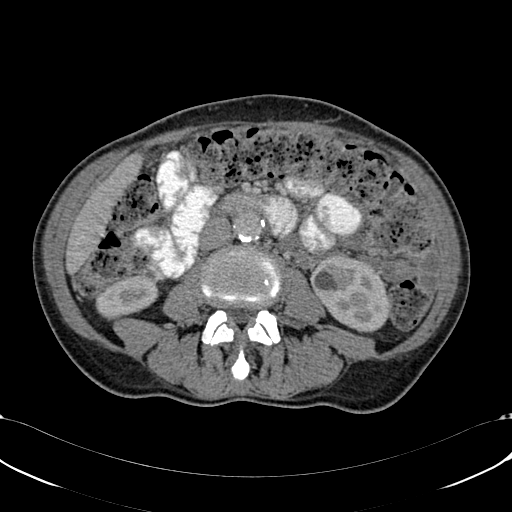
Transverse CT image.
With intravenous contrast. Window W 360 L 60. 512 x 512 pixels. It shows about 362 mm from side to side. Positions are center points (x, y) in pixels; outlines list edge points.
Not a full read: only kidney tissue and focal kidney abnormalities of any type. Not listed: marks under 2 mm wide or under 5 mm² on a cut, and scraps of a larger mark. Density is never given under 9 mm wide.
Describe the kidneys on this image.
Right kidney tissue: outline (130, 276) (145, 276) (152, 280) (158, 286) (158, 295) (155, 302) (137, 313) (128, 314) (117, 318) (103, 318) (96, 310) (96, 299) (98, 295) (113, 284), cut through its lower third. Left kidney tissue: outline (329, 258) (349, 258) (353, 261) (361, 262) (362, 264) (372, 270) (380, 280) (386, 291) (389, 303) (386, 320) (384, 324) (379, 328) (375, 330) (362, 331) (357, 330) (341, 322) (324, 304) (320, 299) (319, 295) (317, 295) (316, 292) (313, 290) (311, 284) (311, 275) (313, 271) (319, 264) (326, 261), at the level of its lower third.
The left kidney has an abnormality of 1.7 x 1.3 cm, medial part, at center (326, 280); mean about 5 HU, near water density, hypodense to the adjacent parenchyma (90 HU).
No abnormality is recorded in the right kidney on this cut.